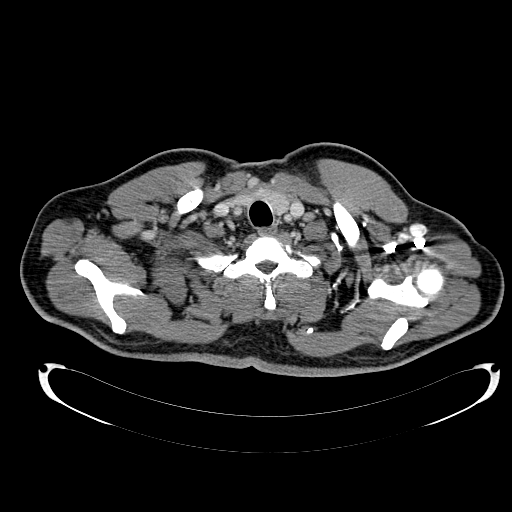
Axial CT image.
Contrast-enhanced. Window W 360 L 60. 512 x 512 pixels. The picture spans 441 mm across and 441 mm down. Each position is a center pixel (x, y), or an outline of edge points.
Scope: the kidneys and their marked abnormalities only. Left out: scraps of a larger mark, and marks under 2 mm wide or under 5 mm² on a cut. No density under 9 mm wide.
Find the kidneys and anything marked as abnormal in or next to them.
This slice is roughly 24 cm above the level of the kidneys and shows no kidney.